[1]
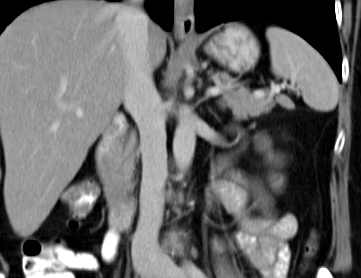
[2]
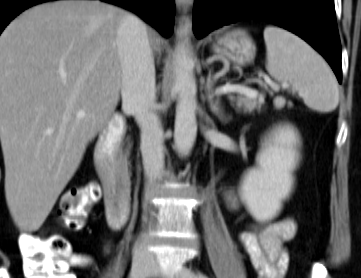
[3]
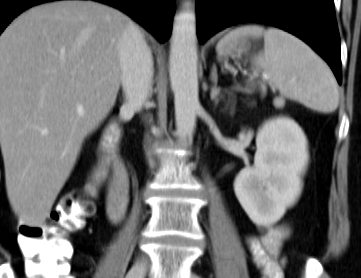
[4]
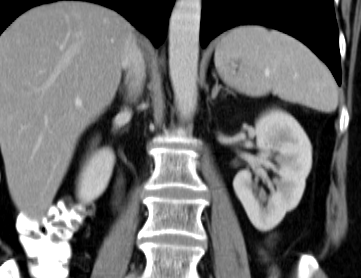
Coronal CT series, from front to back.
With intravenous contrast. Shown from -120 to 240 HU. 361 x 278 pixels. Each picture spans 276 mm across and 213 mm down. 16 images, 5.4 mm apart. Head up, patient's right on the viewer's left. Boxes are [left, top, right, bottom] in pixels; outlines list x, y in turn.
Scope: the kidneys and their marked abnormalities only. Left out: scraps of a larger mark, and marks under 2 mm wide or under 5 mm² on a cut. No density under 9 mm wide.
The left kidney comes into view on image 2. Right kidney: first seen on image 3. On image 3, right kidney [91, 165, 107, 186] and left kidney [232, 115, 310, 229]. Images 1 to 4: no abnormality recorded.
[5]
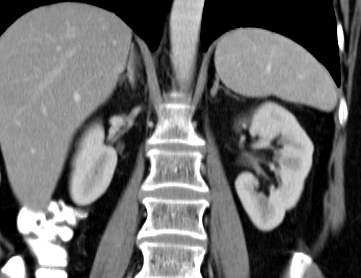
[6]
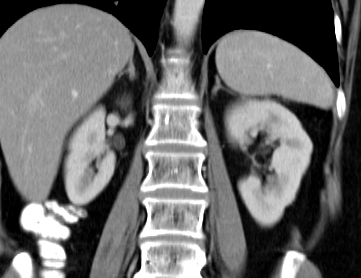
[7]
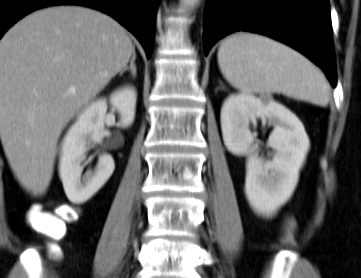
On image 7, right kidney [57, 86, 137, 206] and left kidney [219, 92, 312, 219]. Images 5 to 7: no abnormality recorded.
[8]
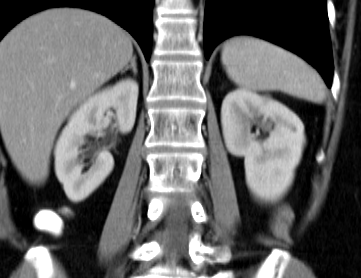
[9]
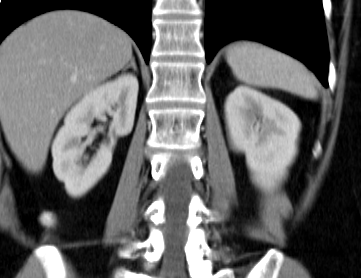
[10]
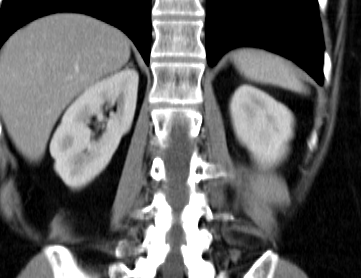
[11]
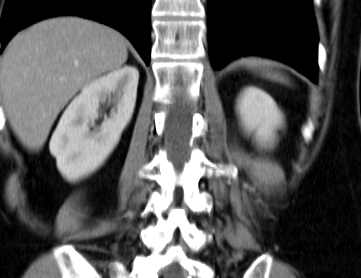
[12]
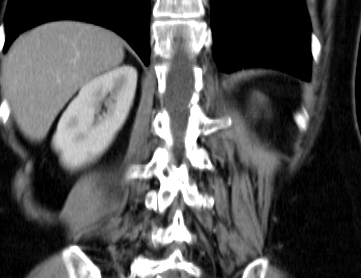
On image 10, right kidney [48, 67, 141, 190] and left kidney [228, 82, 296, 169]. Images 8 to 12: no abnormality recorded. The left kidney ends on image 11.
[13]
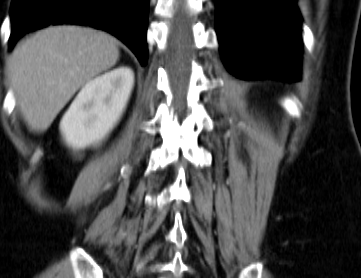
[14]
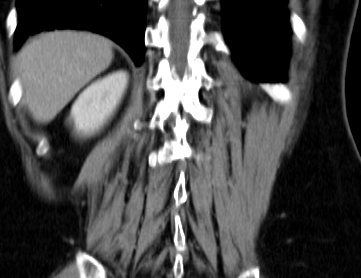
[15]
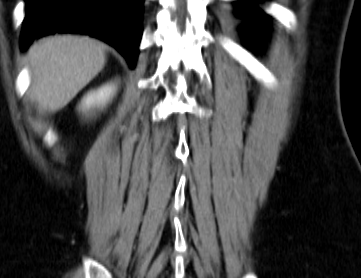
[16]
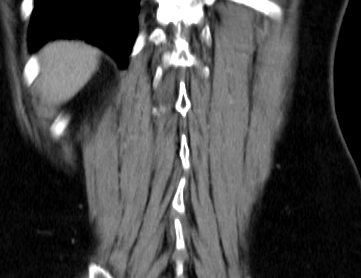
Image 15: right kidney [77, 80, 118, 116]. No abnormality is marked on images 13 to 16. Right kidney: last seen on image 15.
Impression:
Right kidney: about 12 cm long, about 140 mL of kidney tissue, no marked abnormalities.
Left kidney: about 12 cm long, about 150 mL of kidney tissue, no marked abnormalities.